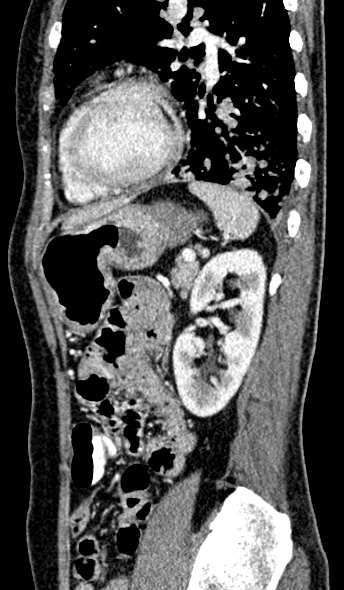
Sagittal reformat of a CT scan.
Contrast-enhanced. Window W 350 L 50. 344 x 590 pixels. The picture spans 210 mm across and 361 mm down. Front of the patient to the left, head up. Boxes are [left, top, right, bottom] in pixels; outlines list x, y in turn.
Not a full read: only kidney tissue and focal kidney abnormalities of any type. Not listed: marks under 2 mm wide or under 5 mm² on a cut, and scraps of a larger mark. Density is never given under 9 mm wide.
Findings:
Left kidney tissue: outline [234, 248, 251, 248, 256, 250, 260, 254, 264, 266, 266, 268, 264, 313, 261, 319, 260, 336, 258, 338, 258, 343, 256, 345, 255, 351, 246, 366, 240, 384, 233, 394, 233, 396, 228, 400, 226, 405, 217, 412, 210, 416, 198, 417, 195, 416, 183, 404, 179, 395, 173, 370, 173, 348, 184, 331, 190, 330, 192, 340, 195, 345, 196, 354, 194, 365, 199, 369, 199, 373, 209, 385, 212, 385, 214, 383, 214, 380, 220, 376, 220, 372, 227, 366, 224, 354, 220, 350, 220, 344, 225, 334, 235, 326, 235, 317, 237, 313, 242, 309, 242, 304, 240, 302, 240, 288, 235, 283, 237, 277, 231, 273, 225, 280, 221, 282, 216, 287, 213, 299, 203, 309, 192, 309, 191, 292, 196, 278, 204, 265, 218, 253, 225, 252, 227, 250].
No focal abnormality is marked in the left kidney on this image.